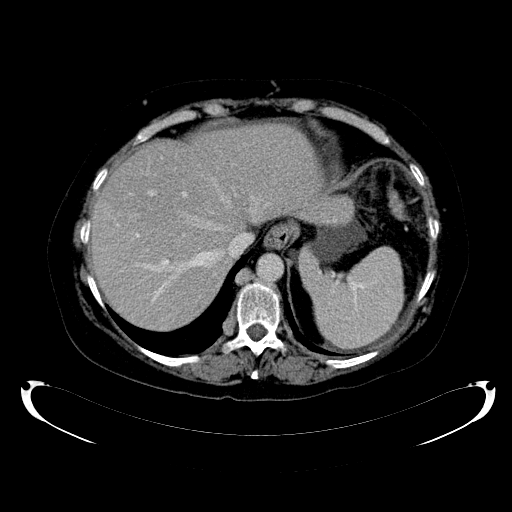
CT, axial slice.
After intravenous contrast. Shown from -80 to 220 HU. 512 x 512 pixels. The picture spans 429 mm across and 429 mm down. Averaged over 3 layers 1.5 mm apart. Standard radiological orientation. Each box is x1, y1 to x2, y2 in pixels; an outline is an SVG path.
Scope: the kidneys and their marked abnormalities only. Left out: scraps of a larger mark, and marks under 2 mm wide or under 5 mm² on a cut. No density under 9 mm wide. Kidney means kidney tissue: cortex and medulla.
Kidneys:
The slice lies above the level of the kidney, by about 4 cm; no kidney tissue is cut.